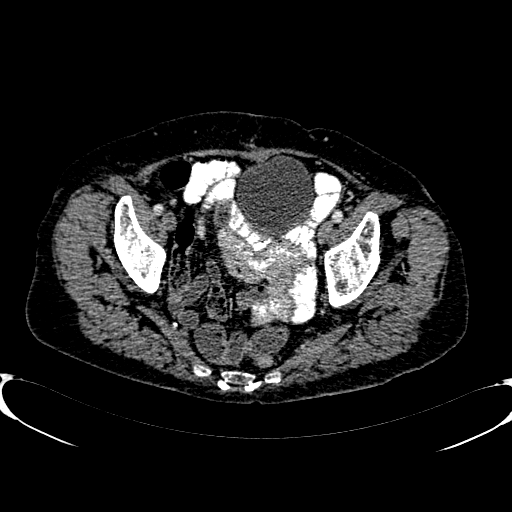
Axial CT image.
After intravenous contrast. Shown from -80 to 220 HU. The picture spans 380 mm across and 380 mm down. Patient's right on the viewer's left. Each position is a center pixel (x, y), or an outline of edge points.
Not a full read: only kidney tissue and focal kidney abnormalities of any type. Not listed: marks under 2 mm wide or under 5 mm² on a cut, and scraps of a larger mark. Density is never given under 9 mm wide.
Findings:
No kidney is on this slice, which lies roughly 9 cm below the level of the kidney.